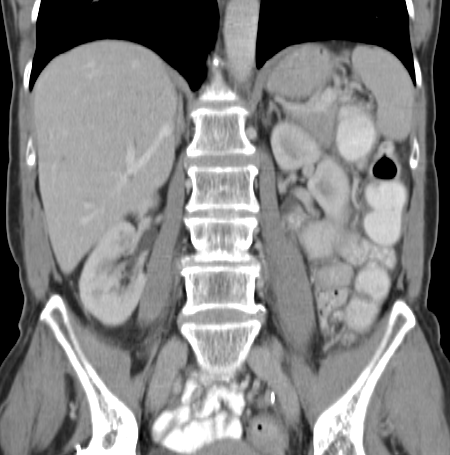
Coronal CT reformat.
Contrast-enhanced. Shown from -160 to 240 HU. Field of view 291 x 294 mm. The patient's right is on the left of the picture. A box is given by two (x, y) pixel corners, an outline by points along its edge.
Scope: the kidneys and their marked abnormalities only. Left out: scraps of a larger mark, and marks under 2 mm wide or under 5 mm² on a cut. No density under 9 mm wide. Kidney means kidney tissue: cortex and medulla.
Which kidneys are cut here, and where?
Right kidney tissue: in two parts, outline (122, 221) (129, 221) (133, 225) (135, 237) (133, 240) (134, 243) (125, 251) (118, 262) (119, 264) (123, 267) (120, 283) (123, 286) (127, 285) (134, 271) (141, 267) (145, 275) (145, 287) (143, 291) (143, 296) (130, 317) (122, 325) (112, 327) (100, 322) (86, 311) (79, 299) (78, 286) (85, 263) (100, 238) (109, 229) and outline (145, 195) (152, 195) (156, 197) (156, 205) (146, 215) (148, 220) (142, 221) (139, 220) (136, 217) (133, 207) (134, 204) (141, 197) (143, 197). Left kidney tissue: (269, 121)-(351, 260).
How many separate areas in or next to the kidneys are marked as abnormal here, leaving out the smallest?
None to list on this cut.
No focal lesion is recorded in the left kidney on this cut.